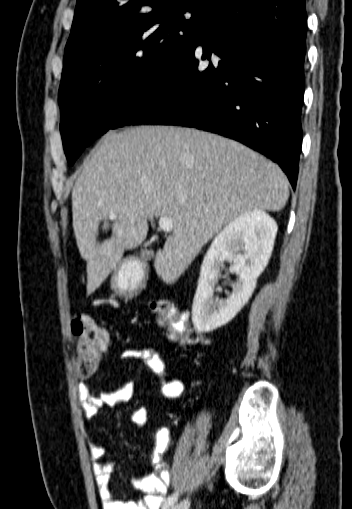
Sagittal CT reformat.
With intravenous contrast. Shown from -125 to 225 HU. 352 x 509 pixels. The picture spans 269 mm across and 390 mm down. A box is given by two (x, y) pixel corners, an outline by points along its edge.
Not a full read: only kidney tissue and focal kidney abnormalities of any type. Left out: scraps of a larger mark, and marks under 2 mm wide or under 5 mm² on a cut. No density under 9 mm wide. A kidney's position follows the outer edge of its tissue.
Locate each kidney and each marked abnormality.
Right kidney tissue: outline (247, 212) (264, 212) (275, 220) (277, 225) (277, 235) (272, 248) (272, 253) (268, 258) (267, 264) (263, 269) (262, 274) (256, 282) (256, 287) (251, 295) (250, 300) (241, 309) (241, 311) (229, 323) (222, 327) (219, 327) (215, 331) (198, 333) (192, 323) (192, 304) (194, 302) (195, 292) (199, 283) (200, 269) (202, 267) (204, 257) (207, 254) (207, 251) (216, 236) (229, 223) (231, 223) (233, 220).
No focal abnormality is marked in the right kidney on this image.